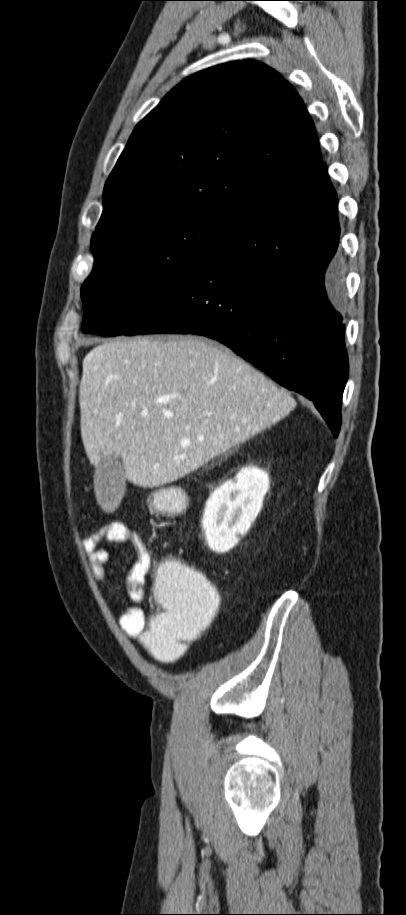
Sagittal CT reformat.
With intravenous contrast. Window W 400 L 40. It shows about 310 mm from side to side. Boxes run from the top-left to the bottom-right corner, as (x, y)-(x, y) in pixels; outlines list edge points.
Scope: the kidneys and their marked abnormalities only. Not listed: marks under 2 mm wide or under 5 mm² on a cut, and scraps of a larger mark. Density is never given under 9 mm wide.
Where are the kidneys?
The right renal parenchyma is at (199, 464)-(271, 554).
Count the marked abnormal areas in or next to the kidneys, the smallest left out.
One.
- Focal abnormality of the right kidney, posterior part, 7 x 4 mm, at (234, 531)-(245, 539).